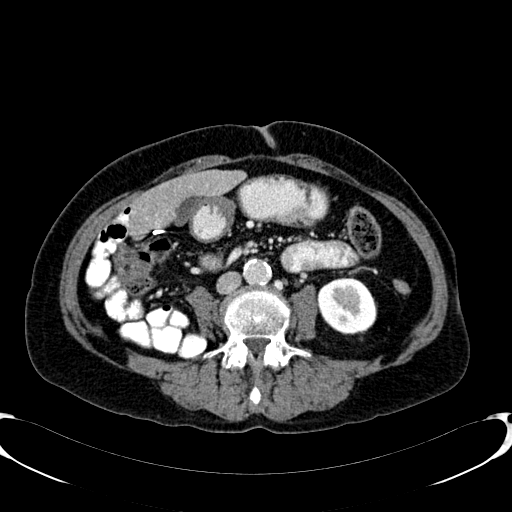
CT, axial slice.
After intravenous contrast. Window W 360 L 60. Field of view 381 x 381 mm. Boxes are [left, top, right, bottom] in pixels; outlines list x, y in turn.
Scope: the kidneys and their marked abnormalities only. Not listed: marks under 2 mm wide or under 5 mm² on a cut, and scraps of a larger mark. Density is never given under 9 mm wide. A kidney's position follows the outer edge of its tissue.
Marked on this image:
The right kidney is not seen on this cut. Left kidney [316, 276, 378, 335], cut through its lower pole.
No focal abnormality is marked in the left kidney on this image.